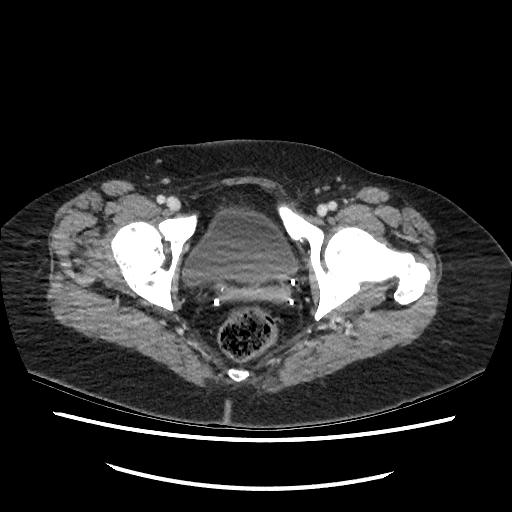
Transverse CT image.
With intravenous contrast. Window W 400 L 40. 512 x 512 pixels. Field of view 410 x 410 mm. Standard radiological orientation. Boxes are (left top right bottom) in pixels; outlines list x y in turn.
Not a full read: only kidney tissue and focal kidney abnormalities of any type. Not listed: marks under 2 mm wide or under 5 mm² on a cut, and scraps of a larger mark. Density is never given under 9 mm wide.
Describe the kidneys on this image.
This slice is about 13 cm below the level of the kidneys and shows no kidney.